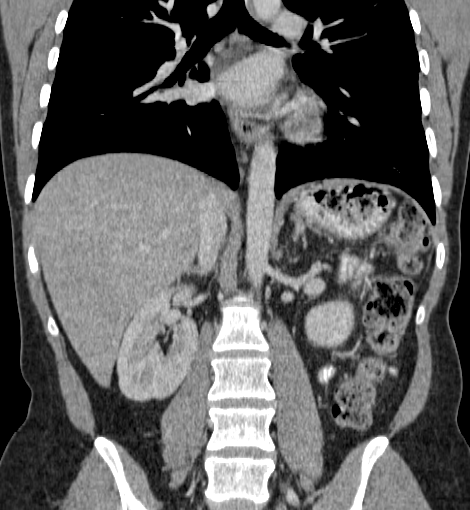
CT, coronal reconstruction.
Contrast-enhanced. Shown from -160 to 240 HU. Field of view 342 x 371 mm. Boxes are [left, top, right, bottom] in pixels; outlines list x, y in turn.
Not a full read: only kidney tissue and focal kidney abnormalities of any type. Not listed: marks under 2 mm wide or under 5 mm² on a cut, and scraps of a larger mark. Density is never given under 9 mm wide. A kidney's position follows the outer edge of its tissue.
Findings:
Right kidney tissue: [114, 287, 200, 405]. Left kidney tissue: [303, 297, 356, 347].
No focal abnormality is marked in either kidney on this image.